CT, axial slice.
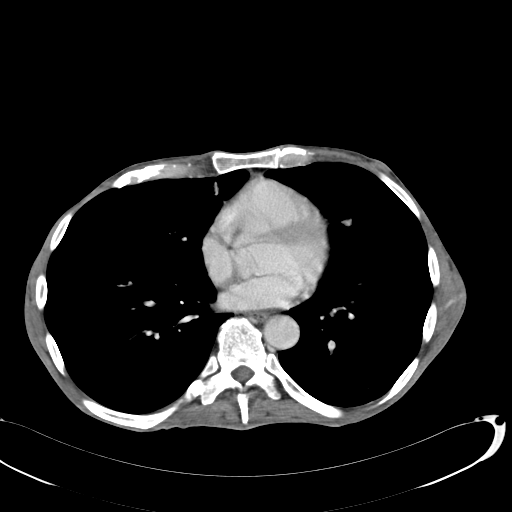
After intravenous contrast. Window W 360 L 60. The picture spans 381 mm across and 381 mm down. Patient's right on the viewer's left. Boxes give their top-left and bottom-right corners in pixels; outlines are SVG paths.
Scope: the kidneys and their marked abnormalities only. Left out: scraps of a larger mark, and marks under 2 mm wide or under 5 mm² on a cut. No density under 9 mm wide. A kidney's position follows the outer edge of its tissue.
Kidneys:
No kidney is on this slice, which lies roughly 15 cm above the level of the kidney.